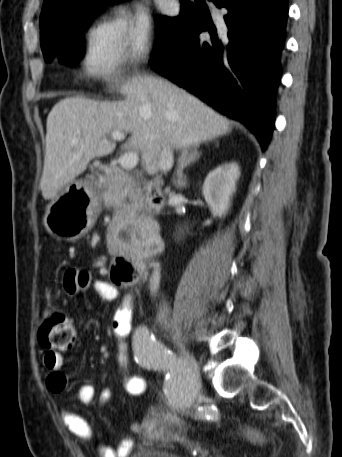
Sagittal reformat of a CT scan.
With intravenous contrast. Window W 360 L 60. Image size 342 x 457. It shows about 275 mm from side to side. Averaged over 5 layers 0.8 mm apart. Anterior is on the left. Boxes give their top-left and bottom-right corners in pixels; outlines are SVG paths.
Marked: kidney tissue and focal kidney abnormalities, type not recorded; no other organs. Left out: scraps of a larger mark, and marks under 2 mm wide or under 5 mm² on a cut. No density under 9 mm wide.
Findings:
Right kidney x1=201 y1=159 x2=242 y2=218.